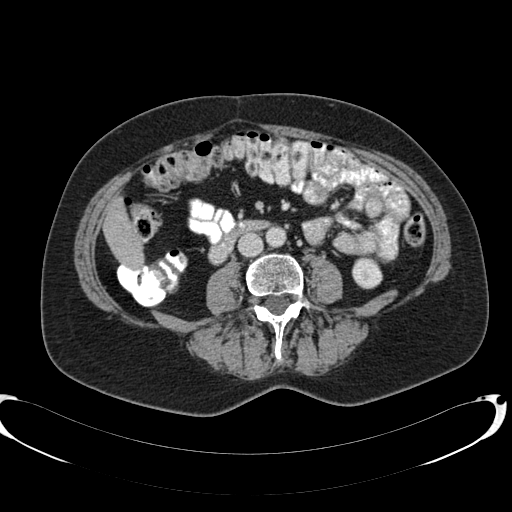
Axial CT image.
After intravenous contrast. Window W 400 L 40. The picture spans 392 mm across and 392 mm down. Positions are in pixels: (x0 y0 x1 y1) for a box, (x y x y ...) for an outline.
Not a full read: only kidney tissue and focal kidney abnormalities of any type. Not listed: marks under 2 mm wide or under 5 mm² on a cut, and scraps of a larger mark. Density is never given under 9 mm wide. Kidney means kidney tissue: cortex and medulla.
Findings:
The right kidney is not seen on this cut. The left renal parenchyma is at (351 257 385 291), at the level of its lower pole.
No focal abnormality is marked in the left kidney on this image.